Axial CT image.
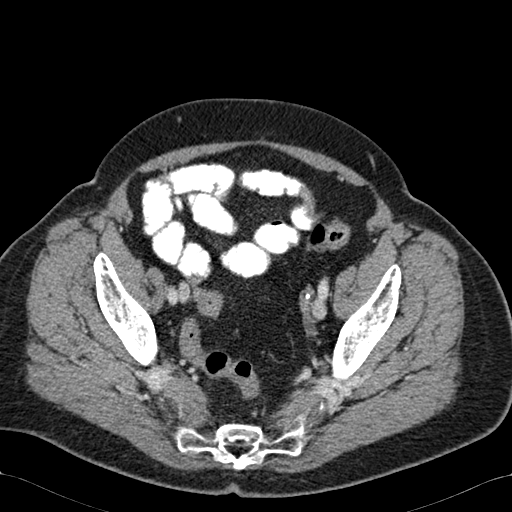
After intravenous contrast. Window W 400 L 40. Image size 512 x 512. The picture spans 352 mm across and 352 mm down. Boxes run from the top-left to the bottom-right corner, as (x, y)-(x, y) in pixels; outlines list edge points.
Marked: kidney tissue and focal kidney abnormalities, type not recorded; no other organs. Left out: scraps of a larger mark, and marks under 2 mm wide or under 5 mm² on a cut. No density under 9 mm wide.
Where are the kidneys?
This slice is about 11 cm below the level of the kidney and shows no kidney.
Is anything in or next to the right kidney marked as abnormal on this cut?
No.
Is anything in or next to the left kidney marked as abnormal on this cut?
No.